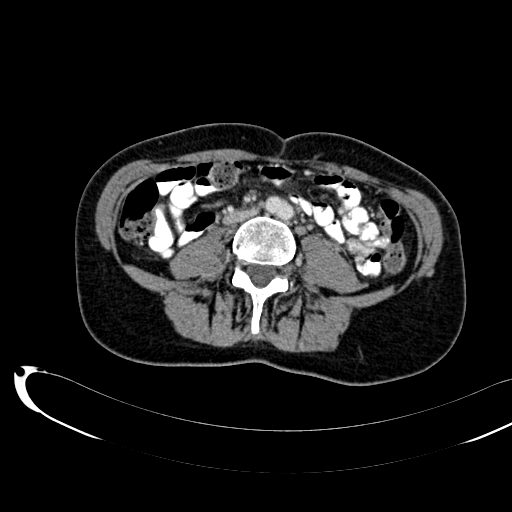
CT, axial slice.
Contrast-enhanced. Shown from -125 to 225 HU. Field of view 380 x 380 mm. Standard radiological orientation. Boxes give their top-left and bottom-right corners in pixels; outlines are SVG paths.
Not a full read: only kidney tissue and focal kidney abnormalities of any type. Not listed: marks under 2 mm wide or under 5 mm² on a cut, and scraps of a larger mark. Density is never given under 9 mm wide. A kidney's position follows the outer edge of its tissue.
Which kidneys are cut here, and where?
The slice lies below the level of the kidneys, by less than 3 cm; no kidney tissue is cut.
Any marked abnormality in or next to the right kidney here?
No.
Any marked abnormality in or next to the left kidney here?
No.